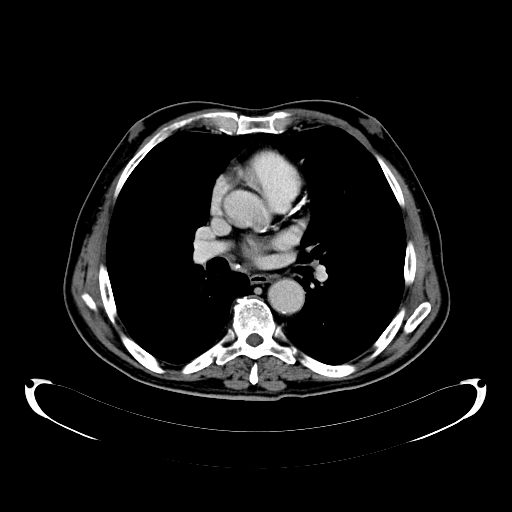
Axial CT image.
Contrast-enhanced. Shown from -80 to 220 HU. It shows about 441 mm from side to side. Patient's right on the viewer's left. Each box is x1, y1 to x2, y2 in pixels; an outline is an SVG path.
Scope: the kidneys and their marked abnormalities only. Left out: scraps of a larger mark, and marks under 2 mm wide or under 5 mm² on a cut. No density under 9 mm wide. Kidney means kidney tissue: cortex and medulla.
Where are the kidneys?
No kidney is on this slice, which lies roughly 13 cm above the level of the kidneys.
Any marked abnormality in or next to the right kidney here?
No.
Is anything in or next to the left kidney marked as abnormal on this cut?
No.